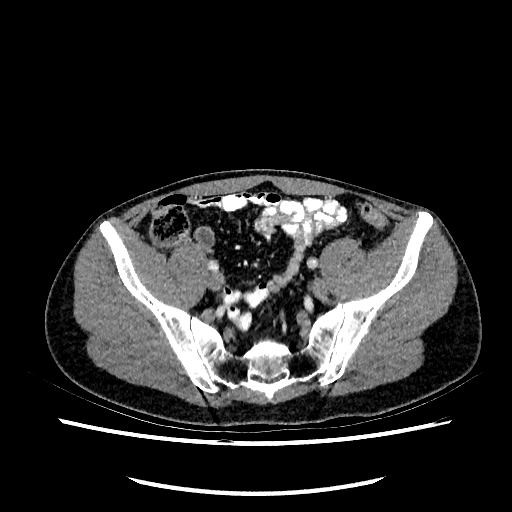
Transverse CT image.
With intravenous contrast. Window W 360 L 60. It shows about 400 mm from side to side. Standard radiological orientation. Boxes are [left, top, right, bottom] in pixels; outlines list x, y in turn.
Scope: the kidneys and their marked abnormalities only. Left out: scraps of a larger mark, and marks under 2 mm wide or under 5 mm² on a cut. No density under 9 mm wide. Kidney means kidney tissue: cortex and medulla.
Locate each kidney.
The slice lies below the level of the kidneys, by roughly 11 cm; no kidney tissue is cut.
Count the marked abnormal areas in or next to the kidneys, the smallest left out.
None.